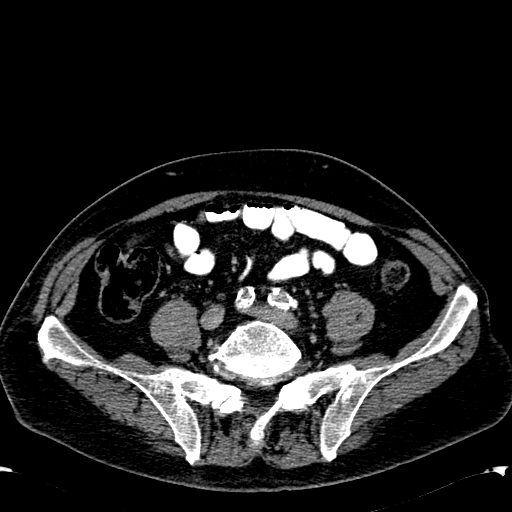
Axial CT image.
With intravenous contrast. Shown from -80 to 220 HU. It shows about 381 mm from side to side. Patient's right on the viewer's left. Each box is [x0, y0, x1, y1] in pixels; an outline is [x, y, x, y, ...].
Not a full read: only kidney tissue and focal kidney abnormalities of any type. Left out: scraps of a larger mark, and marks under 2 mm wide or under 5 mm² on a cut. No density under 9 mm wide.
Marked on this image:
No kidney is on this slice, which lies roughly 6 cm below the level of the kidneys.